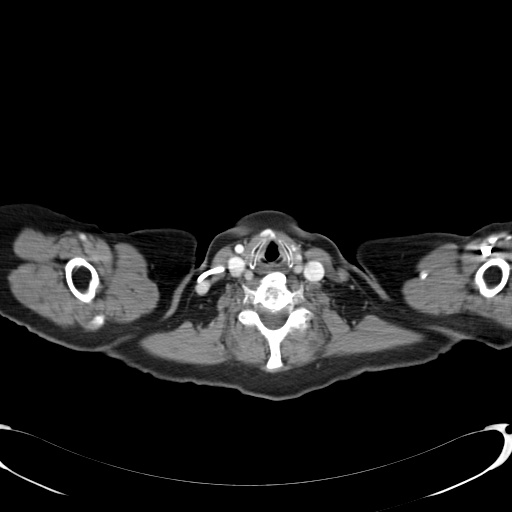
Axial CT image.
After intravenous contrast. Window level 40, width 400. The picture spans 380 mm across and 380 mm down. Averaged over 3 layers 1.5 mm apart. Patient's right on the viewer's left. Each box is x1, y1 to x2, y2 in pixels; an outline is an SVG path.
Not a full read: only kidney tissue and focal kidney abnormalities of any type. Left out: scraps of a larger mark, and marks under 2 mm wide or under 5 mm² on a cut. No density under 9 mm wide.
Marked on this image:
The slice lies above the level of the kidneys, by about 29 cm; no kidney tissue is cut.